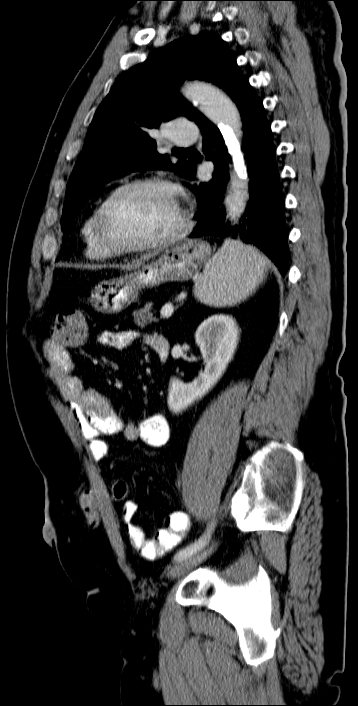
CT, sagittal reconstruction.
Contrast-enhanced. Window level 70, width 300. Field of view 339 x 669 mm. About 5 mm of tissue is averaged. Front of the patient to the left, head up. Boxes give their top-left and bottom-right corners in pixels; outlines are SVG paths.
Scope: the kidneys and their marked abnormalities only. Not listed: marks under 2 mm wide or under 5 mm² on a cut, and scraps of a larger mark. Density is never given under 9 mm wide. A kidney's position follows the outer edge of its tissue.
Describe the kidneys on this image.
Left kidney x1=166 y1=311 x2=242 y2=415.
No focal abnormality is marked in the left kidney on this image.